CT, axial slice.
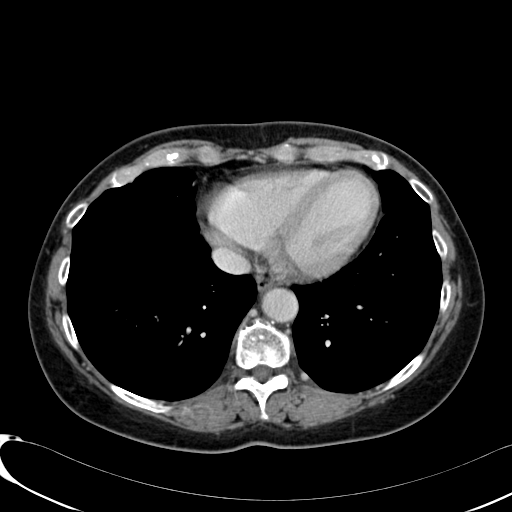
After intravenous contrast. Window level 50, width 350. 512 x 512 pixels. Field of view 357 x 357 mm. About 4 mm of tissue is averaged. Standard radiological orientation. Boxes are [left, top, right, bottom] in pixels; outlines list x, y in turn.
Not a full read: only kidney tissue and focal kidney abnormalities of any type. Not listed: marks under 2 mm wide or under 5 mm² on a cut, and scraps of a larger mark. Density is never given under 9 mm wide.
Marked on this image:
This slice is roughly 6 cm above the level of the kidneys and shows no kidney.